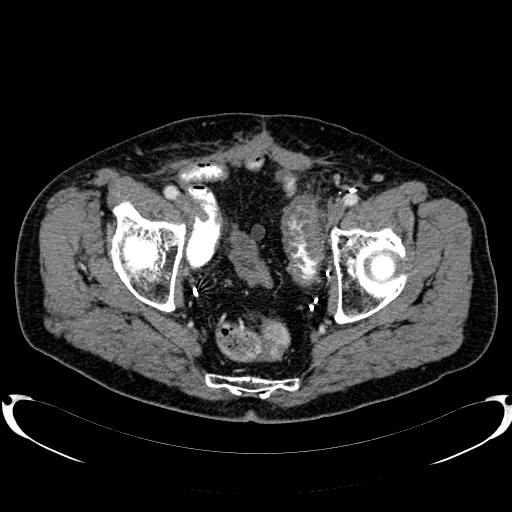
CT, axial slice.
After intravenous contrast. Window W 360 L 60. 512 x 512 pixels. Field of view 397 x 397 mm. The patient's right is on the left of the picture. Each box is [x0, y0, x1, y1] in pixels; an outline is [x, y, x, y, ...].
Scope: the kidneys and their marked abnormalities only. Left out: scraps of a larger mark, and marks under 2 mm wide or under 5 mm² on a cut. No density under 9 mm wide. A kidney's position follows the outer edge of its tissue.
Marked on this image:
The slice lies below the level of the kidneys, by roughly 14 cm; no kidney tissue is cut.